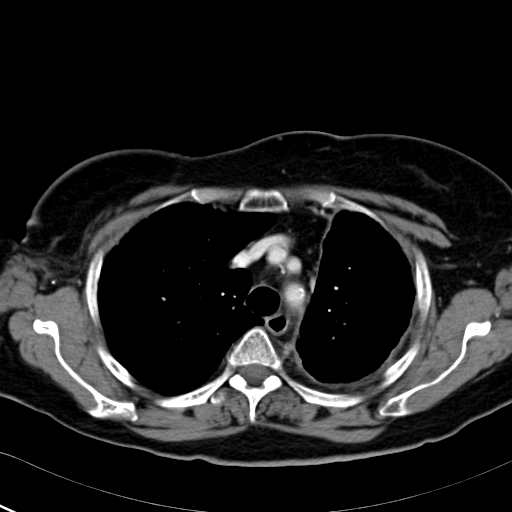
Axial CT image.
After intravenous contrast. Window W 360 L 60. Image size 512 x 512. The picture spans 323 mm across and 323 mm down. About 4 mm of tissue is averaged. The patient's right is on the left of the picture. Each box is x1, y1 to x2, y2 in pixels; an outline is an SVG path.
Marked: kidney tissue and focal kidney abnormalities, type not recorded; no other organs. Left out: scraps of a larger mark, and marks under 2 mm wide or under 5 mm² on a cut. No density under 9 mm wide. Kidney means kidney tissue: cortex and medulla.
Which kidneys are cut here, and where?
This slice is about 20 cm above the level of the kidneys and shows no kidney.
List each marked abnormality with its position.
None.